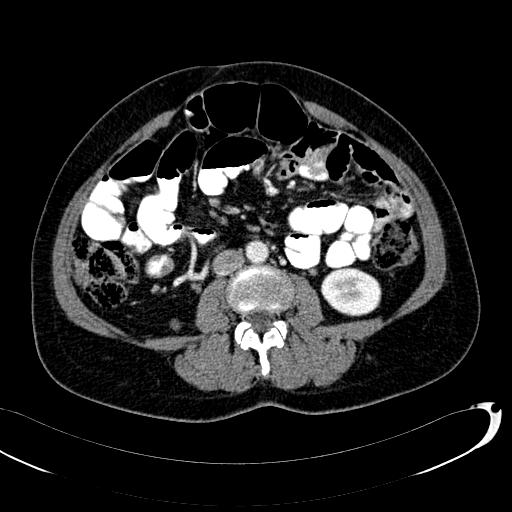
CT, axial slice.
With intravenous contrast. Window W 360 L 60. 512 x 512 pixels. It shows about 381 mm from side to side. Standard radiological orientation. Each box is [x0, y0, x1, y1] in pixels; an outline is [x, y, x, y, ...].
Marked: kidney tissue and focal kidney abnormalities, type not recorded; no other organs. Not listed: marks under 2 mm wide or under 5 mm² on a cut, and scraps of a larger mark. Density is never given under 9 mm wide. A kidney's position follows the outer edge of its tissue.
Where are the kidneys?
The right kidney is not seen on this cut. Left kidney tissue: outline [350, 268, 364, 271, 365, 273, 371, 275, 379, 284, 379, 302, 376, 308, 371, 312, 366, 314, 358, 314, 356, 316, 355, 314, 340, 312, 339, 310, 333, 308, 329, 304, 327, 299, 324, 297, 323, 289, 321, 286, 323, 285, 325, 277, 332, 271], at the level of its lower third.
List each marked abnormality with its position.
No focal abnormality is marked in the left kidney on this image.